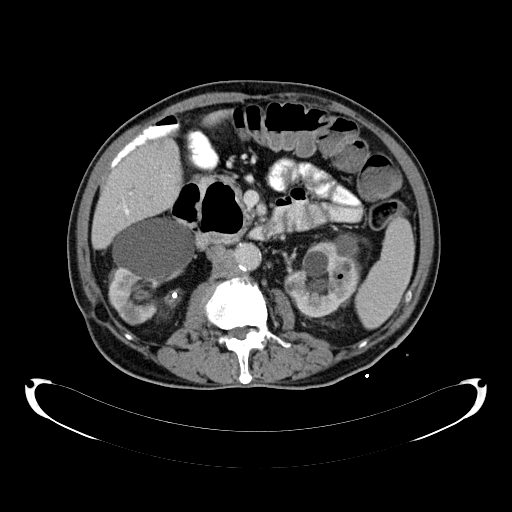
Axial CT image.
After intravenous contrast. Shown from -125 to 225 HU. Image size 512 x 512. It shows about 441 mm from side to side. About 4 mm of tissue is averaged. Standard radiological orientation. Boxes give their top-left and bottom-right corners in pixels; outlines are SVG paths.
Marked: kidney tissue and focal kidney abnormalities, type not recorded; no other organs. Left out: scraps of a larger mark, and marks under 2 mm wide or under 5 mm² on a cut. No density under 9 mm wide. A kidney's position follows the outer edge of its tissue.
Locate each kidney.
Right kidney tissue: outline M118 267L127 270L135 276L142 279H159L160 282V278H163L164 281L154 286L147 283H140L131 292V297L137 305L152 304L154 306L153 316L141 324L131 325L128 322H136L139 319V318L136 316V310L133 306H125L123 308L122 311L125 315V319H122L117 311L111 305L108 298V289L114 280V274L118 271Z. Left kidney tissue: outline M320 241L336 242L337 254L343 258H346L341 266L343 270L348 272L352 268V266L347 258H353L358 262L361 267V283L356 292L345 301L336 311L331 313V315L325 317H310L301 314L296 308L294 301L285 293L284 280L289 272L299 268L301 270L304 268L307 274L306 279L308 292L314 291L323 296L328 292L329 276L326 273L329 262L328 257L321 251H311L306 253L311 244Z.
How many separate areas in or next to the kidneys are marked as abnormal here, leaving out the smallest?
Seven.
- 15 x 7 mm focal abnormality of the right kidney, at x1=107 y1=268 x2=119 y2=286.
- Focal abnormality of the right kidney, 72 x 53 mm, outline M152 217H170L184 224L190 230L193 236L194 254L189 263L169 277L160 279H141L116 265L112 257V242L118 234L131 224L139 220Z; average density 15 HU, close to water in density.
- Right renal focal abnormality, at x1=121 y1=305 x2=140 y2=323; seen only at its margin on this cut.
- Focal abnormality of the left kidney, at x1=286 y1=282 x2=296 y2=292; only its edge is cut here.
- Focal abnormality of the left kidney, anterior part, 24 x 23 mm, at x1=302 y1=250 x2=330 y2=278; mean about 5 HU, close to water in density, hypodense to the adjacent parenchyma (95 HU).
- Focal abnormality of the left kidney, anterolateral part, 22 x 20 mm, at x1=335 y1=233 x2=361 y2=259; about 20 HU inside, darker than the nearby kidney tissue (about 95 HU).
- The left kidney has a focal abnormality of 10 x 9 mm, at x1=340 y1=259 x2=353 y2=273; average density 15 HU, near water density.